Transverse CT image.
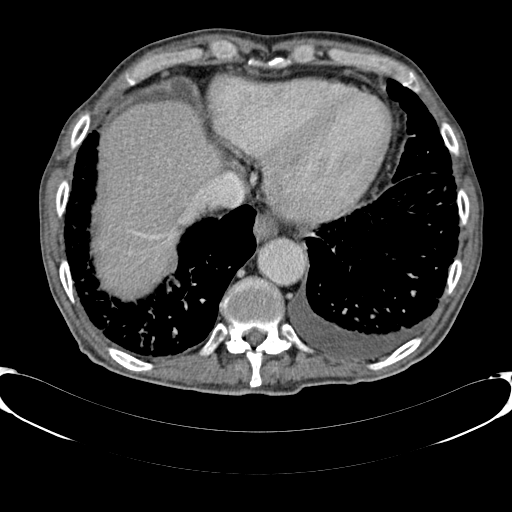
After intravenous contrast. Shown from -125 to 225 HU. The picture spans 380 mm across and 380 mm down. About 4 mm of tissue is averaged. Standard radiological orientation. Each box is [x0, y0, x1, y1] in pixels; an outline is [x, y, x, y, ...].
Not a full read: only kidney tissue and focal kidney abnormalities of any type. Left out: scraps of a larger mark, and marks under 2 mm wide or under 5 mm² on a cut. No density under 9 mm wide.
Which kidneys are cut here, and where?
The slice lies above the level of the kidneys, by about 3 cm; no kidney tissue is cut.
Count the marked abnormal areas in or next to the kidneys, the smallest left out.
None.